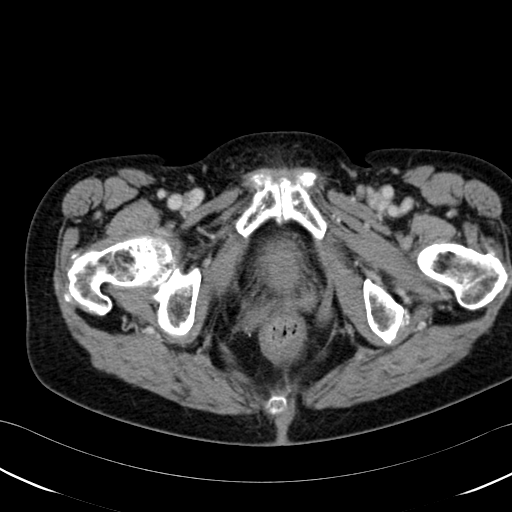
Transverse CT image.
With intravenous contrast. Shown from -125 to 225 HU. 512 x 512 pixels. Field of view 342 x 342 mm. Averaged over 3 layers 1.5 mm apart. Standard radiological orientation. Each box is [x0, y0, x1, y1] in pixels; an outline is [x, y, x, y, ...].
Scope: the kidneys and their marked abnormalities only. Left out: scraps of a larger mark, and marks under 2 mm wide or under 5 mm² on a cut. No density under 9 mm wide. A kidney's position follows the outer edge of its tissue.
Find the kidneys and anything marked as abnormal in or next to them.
No kidney is on this slice, which lies roughly 16 cm below the level of the kidneys.